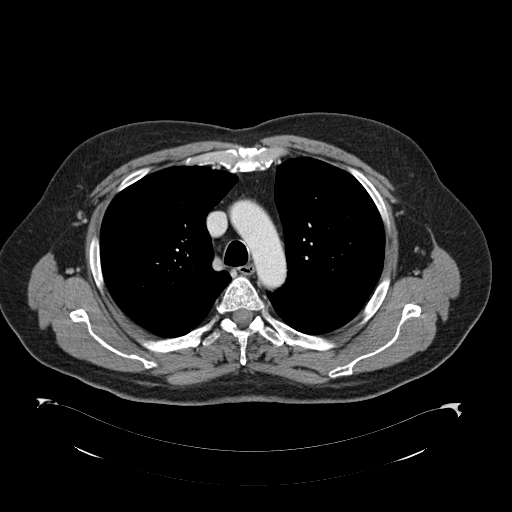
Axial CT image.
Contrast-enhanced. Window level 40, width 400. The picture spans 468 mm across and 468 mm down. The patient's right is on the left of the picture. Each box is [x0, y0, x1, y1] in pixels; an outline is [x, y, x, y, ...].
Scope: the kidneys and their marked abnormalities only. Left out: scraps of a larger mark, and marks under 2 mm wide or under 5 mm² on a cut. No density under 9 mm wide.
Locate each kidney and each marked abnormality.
The slice lies above the level of the kidneys, by roughly 19 cm; no kidney tissue is cut.